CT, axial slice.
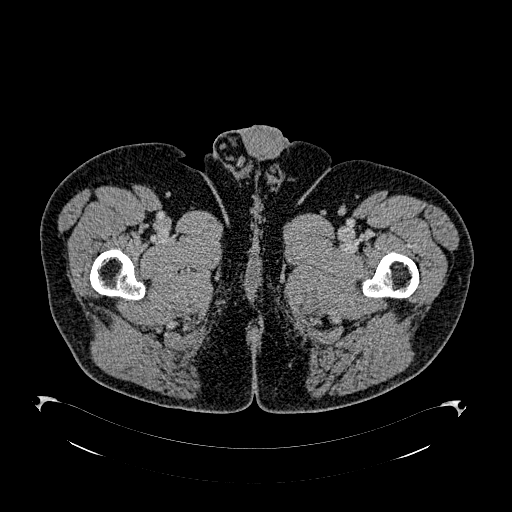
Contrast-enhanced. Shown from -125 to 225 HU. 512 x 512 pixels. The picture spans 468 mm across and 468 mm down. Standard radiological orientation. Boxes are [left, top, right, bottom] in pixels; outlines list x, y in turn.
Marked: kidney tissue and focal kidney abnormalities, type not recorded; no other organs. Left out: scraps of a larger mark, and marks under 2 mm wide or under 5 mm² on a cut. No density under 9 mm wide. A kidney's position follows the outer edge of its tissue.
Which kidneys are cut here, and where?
No kidney is on this slice, which lies roughly 30 cm below the level of the kidneys.
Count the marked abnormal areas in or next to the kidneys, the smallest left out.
None.